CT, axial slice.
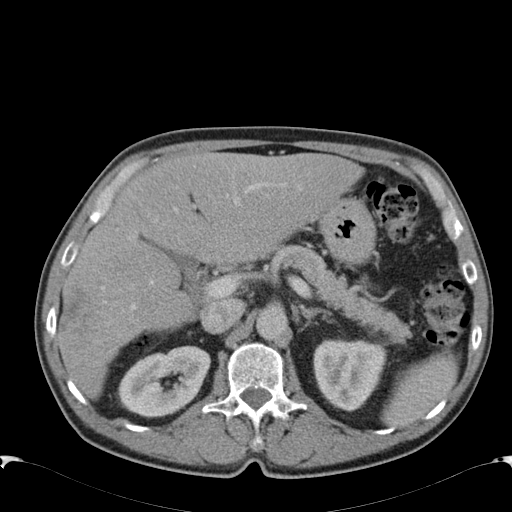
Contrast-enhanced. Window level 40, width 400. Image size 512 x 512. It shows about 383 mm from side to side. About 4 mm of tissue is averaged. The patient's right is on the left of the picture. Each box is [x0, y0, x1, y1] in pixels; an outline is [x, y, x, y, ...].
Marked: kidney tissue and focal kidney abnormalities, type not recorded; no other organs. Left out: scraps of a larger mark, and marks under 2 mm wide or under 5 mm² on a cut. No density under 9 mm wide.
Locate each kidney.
The right renal parenchyma is at [117, 344, 212, 419]. The left renal parenchyma is at [312, 339, 388, 413], at the level of its upper pole.
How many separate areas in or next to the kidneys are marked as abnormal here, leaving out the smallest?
None.
No focal abnormality is marked in either kidney on this image.